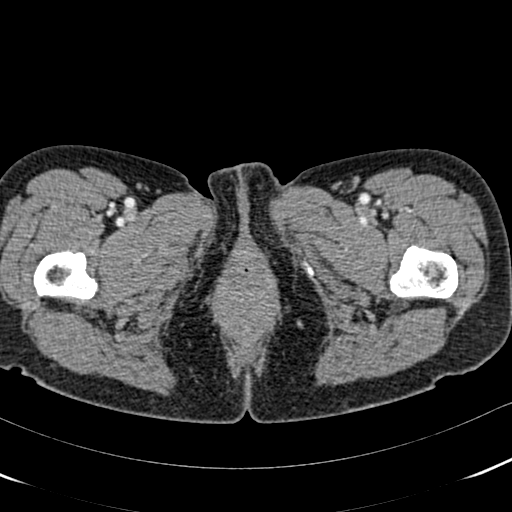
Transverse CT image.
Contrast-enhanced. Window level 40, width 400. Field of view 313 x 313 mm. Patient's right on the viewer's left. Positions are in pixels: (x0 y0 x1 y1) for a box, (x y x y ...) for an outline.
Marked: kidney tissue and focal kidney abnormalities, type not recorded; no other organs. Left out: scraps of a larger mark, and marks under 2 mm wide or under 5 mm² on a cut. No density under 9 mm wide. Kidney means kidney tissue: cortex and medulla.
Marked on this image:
The slice lies below the level of the kidneys, by roughly 23 cm; no kidney tissue is cut.